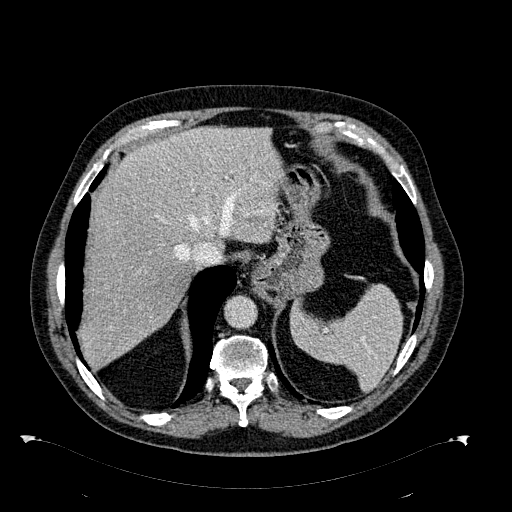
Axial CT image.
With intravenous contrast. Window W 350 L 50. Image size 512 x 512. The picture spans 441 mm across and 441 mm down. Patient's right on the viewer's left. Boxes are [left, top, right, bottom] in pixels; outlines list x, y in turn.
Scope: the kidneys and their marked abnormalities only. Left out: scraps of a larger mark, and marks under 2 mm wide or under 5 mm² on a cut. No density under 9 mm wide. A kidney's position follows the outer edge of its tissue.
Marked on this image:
No kidney is on this slice, which lies less than 3 cm above the level of the kidneys.